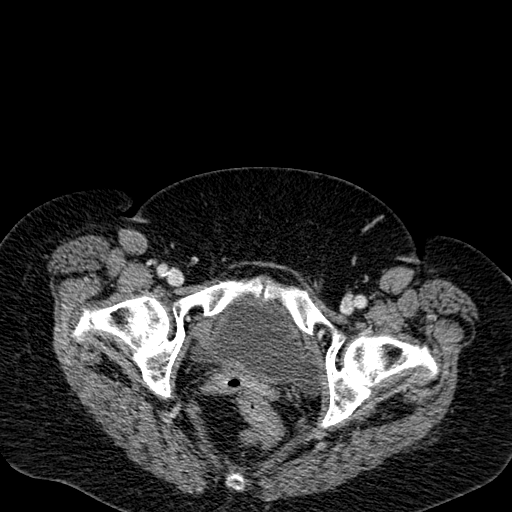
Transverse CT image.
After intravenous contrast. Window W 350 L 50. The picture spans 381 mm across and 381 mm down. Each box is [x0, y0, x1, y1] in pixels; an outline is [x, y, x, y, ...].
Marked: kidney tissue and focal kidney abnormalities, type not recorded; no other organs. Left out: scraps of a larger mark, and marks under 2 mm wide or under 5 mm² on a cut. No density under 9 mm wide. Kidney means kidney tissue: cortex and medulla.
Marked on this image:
This slice is about 16 cm below the level of the kidneys and shows no kidney.